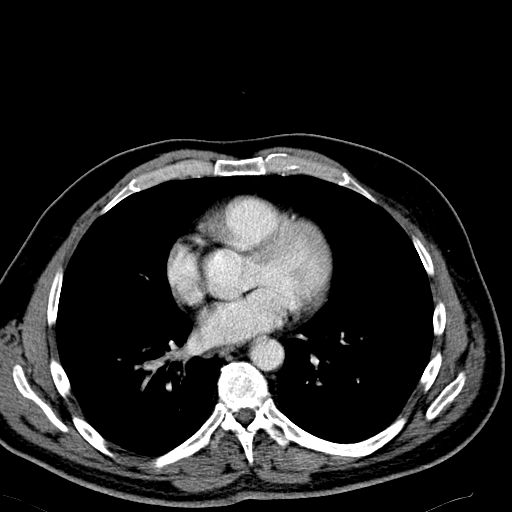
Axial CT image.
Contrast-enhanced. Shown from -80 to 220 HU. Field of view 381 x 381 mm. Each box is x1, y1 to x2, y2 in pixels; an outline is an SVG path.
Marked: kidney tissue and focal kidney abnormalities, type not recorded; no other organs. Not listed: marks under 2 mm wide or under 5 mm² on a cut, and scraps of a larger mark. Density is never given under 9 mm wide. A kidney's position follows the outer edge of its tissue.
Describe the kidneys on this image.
The slice lies above the level of the kidneys, by about 11 cm; no kidney tissue is cut.